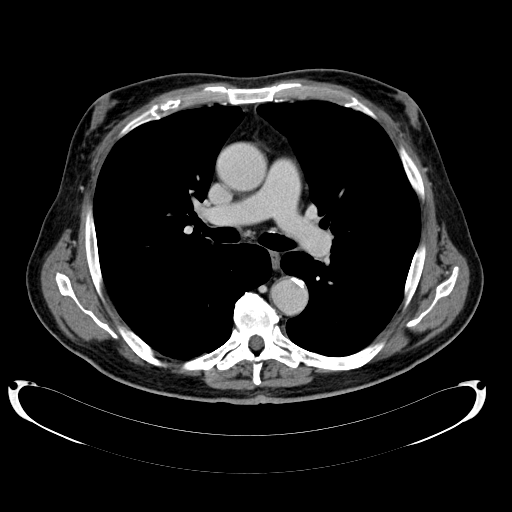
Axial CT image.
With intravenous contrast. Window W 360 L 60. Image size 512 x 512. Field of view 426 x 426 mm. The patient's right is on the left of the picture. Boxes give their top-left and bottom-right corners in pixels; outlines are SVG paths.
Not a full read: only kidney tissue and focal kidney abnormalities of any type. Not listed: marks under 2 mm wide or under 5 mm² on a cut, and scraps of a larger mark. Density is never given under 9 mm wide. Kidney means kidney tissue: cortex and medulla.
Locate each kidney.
This slice is about 15 cm above the level of the kidneys and shows no kidney.
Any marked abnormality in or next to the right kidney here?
No.
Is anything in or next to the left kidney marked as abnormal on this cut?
No.